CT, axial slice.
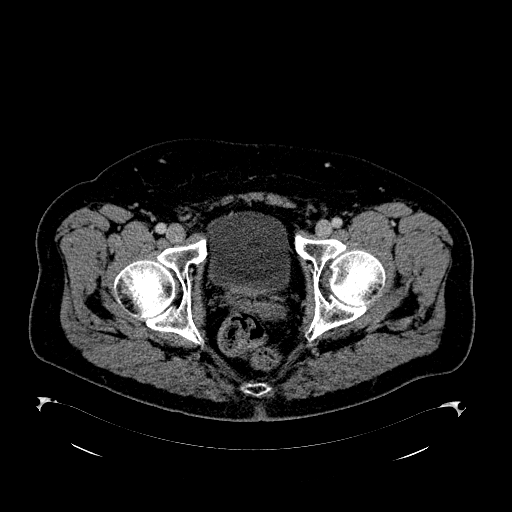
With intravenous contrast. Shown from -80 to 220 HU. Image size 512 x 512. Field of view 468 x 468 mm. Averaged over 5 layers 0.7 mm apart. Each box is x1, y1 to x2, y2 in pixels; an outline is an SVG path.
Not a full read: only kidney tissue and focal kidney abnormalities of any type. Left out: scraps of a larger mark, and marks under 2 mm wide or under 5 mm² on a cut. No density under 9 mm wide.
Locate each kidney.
The slice lies below the level of the kidneys, by about 21 cm; no kidney tissue is cut.
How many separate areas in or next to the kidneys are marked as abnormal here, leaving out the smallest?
None.